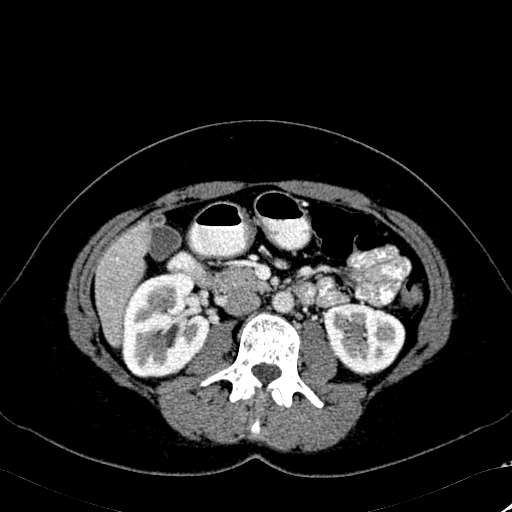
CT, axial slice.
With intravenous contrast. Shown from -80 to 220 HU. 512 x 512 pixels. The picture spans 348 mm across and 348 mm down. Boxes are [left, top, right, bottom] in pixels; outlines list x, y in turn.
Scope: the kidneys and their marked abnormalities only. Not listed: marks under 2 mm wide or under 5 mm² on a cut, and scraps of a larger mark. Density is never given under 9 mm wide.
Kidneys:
Right kidney [120, 273, 210, 378], at the level of its middle third. Left kidney tissue: [322, 302, 407, 376], cut through its lower third.
No abnormality is recorded in either kidney on this cut.